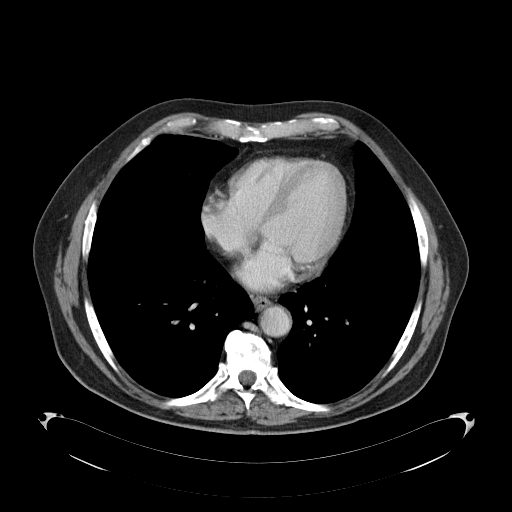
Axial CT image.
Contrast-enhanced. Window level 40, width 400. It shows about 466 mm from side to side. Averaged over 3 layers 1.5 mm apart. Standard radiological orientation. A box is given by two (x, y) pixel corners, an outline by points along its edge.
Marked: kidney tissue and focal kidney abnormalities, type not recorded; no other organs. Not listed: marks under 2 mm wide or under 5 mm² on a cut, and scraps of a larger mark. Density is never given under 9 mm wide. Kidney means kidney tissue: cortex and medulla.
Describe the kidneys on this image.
This slice is roughly 13 cm above the level of the kidneys and shows no kidney.